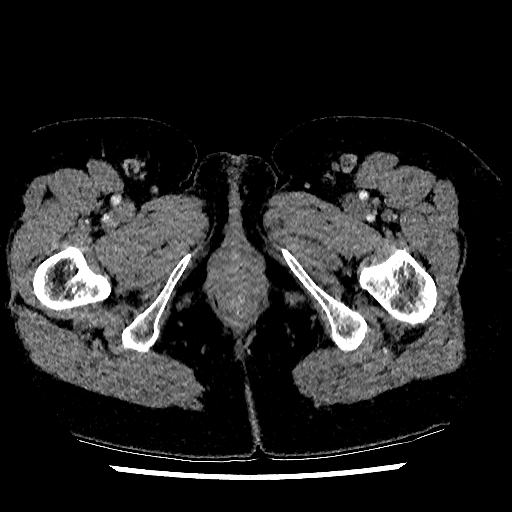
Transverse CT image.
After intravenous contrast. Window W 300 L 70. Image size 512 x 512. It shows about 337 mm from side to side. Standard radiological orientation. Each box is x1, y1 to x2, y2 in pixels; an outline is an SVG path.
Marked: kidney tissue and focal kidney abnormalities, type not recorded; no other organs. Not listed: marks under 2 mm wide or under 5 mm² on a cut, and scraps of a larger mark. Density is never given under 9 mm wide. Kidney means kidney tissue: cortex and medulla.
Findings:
The slice lies below the level of the kidneys, by roughly 23 cm; no kidney tissue is cut.